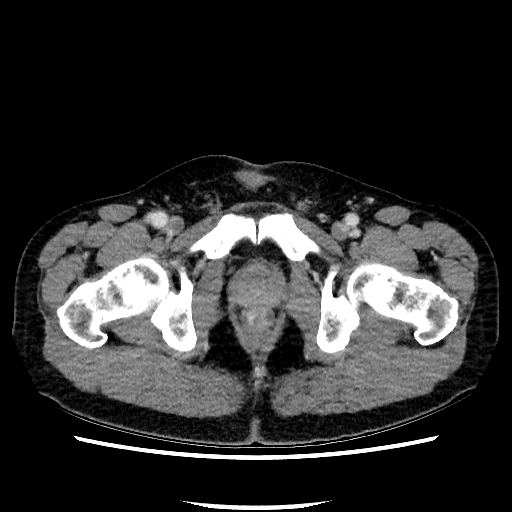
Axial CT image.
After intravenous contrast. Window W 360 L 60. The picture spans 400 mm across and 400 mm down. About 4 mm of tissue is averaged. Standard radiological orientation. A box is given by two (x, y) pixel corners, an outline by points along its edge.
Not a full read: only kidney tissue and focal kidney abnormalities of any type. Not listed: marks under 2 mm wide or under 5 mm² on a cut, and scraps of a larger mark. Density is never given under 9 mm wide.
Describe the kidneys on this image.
The slice lies below the level of the kidneys, by about 21 cm; no kidney tissue is cut.